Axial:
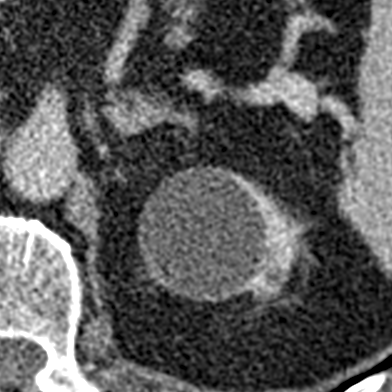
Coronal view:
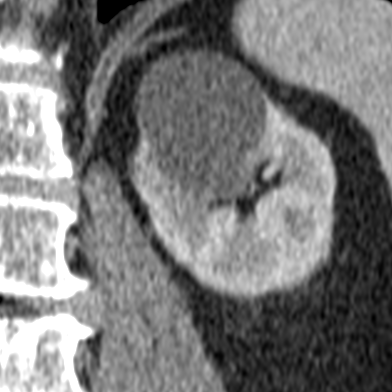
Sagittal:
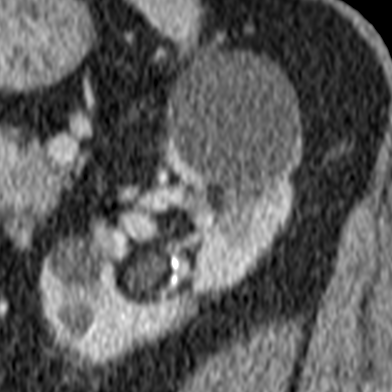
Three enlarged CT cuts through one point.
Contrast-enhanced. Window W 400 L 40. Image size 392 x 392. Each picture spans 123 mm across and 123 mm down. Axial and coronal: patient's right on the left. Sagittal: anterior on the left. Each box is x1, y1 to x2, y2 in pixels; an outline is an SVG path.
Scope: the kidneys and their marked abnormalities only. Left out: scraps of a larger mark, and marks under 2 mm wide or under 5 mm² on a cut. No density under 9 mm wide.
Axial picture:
Left kidney tissue: outline M233 172L248 174L253 179H256L284 205L296 224L302 242L301 251L294 263L284 273V276L269 291L263 294H242L241 289L257 277L262 267V262L269 247V226L262 209L255 202L252 194L232 177Z; the slice crosses its upper third.
| Finding and side | Description | Size on this cut | Attenuation | Position |
|---|---|---|---|---|
| focal abnormality, left kidney | medial part | 43 by 39 mm | mean about 5 HU, near water density | outline M203 167L220 169L241 182L252 193L255 201L262 208L269 225V248L257 278L243 289L234 291L218 299H196L166 284L155 271L140 234L142 210L147 200L157 190L160 182L184 169H201Z |
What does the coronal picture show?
Left kidney tissue: outline M266 99L324 144L332 168L336 172L335 221L328 255L315 275L286 290L255 299H246L216 289L195 276L173 255L155 232L146 206L140 197L137 184L138 182H151L147 176L148 172L163 171L173 176L197 199H209L218 204L233 206L242 218H247L252 215L256 211L258 203L281 174L265 161L260 162L251 172L247 169V162L252 152L269 130V116L264 101Z.
| Finding and side | Description | Size on this cut | Attenuation | Position |
|---|---|---|---|---|
| focal abnormality, left kidney | medial upper third | 49 by 48 mm | - | outline M170 51H219L231 57L242 70L246 71L257 82L269 114V132L254 150L247 164L249 179L238 189L229 190L216 199H196L173 177L162 171L147 173L152 182L150 184H143L133 178L132 168L137 161L145 162L152 159L149 145L145 141L142 126L137 116V96L140 81L148 66Z |
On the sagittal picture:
Left kidney tissue: in two parts, outline M43 269L65 285H95L102 278L103 273L109 272L115 288L120 292L121 299L128 305L135 303H157L173 298L179 300L187 307L183 312L182 317L169 329L149 335L143 342L137 343L127 349L122 355L109 362L91 366L88 363L80 361L56 340L45 317L41 290V272Z and outline M168 140L173 141L181 157L199 175L205 180H210L217 185L225 186L235 199H254L262 190L273 185L286 170L290 167L294 168L292 204L288 217L273 237L264 254L254 265L243 276L222 289L202 290L197 282L199 240L196 236L195 222L193 219L194 207L171 158L167 146Z.
| Finding and side | Description | Size on this cut | Attenuation | Position |
|---|---|---|---|---|
| focal abnormality, left kidney | anterior part | 19 by 16 mm | - | x1=45 y1=239 x2=108 y2=288 |
| focal abnormality, left kidney | anterior lower third | 12 by 11 mm | - | x1=56 y1=303 x2=96 y2=340 |
| focal abnormality, left kidney | upper third | 48 by 41 mm | - | outline M217 51H256L260 53L279 68L296 95V104L299 111V149L296 160L273 186L264 190L255 199H233L225 187L202 179L182 160L172 141L169 130L168 111L175 82L191 66Z |
The focal abnormality at x1=138 y1=165 x2=271 y2=301 (axial), x1=130 y1=49 x2=271 y2=202 (coronal) and x1=166 y1=49 x2=301 y2=201 (sagittal) is one and the same: left kidney, upper third, transverse 43 mm, AP 41 mm, craniocaudal 47 mm.